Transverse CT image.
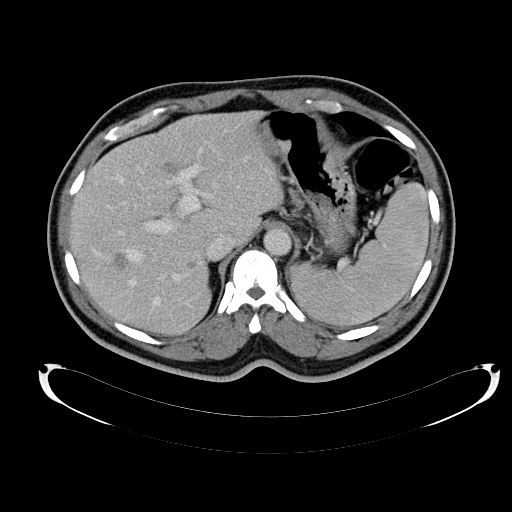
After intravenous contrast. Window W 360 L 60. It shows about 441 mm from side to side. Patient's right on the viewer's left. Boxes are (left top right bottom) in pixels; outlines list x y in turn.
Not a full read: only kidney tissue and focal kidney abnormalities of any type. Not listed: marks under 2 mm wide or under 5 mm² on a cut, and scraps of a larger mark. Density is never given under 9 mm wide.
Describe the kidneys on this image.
The slice lies above the level of the kidneys, by less than 3 cm; no kidney tissue is cut.